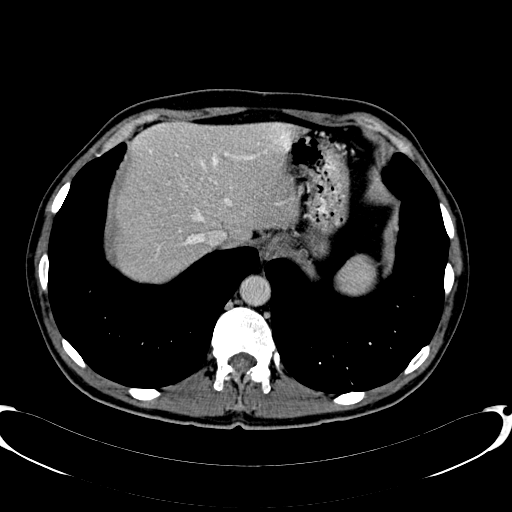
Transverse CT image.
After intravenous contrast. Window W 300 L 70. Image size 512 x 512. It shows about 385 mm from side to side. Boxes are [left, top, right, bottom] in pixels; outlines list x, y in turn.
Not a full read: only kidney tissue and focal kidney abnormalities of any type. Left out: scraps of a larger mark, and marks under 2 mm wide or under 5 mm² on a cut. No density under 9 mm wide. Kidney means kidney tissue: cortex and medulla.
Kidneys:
This slice is roughly 4 cm above the level of the kidneys and shows no kidney.